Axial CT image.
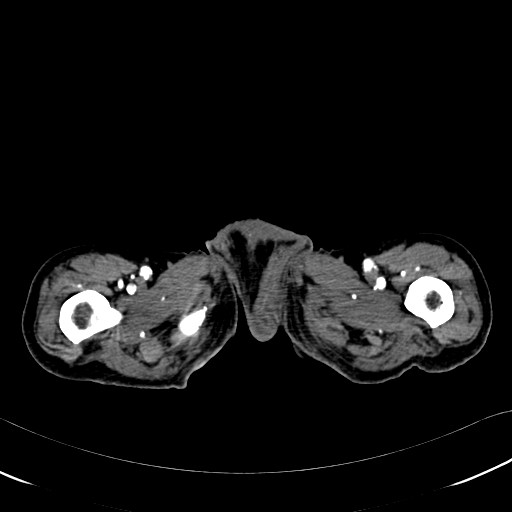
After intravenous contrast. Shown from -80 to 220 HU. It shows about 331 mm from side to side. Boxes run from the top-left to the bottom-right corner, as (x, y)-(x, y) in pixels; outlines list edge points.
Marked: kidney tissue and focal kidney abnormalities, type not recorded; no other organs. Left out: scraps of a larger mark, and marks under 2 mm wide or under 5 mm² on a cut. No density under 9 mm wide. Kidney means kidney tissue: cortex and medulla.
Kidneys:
This slice is about 27 cm below the level of the kidneys and shows no kidney.